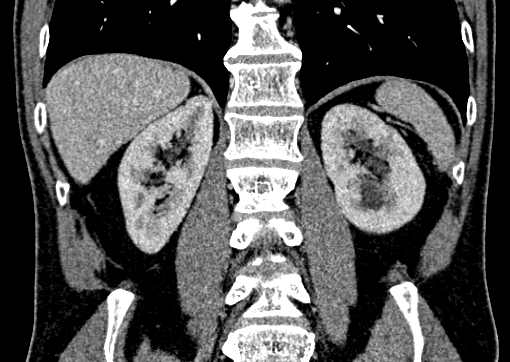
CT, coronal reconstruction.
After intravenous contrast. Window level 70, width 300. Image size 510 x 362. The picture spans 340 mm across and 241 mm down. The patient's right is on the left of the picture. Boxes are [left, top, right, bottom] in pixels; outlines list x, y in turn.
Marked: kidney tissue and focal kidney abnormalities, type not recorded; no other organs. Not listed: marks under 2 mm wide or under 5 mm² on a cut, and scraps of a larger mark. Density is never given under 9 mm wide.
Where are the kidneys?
Right kidney [116, 94, 215, 255]. Left kidney tissue: [320, 102, 428, 234].
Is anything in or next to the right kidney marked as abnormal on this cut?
No. No abnormality is recorded in the right kidney on this cut.
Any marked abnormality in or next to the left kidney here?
Yes. Left renal abnormality, at point (373, 201); drawn on only a few slices.